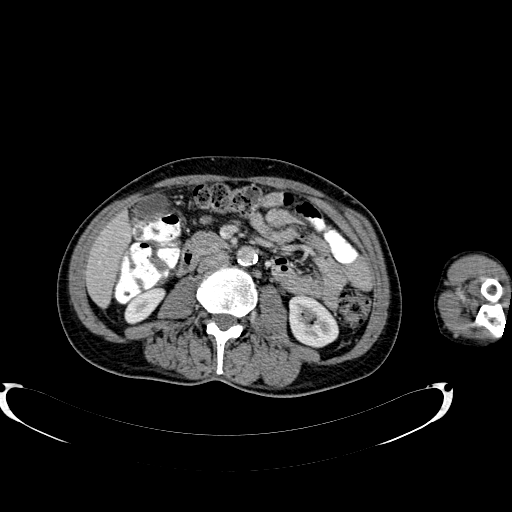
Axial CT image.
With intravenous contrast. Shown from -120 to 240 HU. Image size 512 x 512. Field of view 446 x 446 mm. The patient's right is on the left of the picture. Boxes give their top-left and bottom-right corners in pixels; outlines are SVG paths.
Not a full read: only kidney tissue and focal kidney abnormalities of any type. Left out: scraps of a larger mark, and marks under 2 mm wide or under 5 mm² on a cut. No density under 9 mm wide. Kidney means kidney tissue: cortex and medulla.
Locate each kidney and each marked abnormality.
Right kidney tissue: outline M158 288L166 289V296L163 298L154 311L139 323L135 324L128 323L125 318V311L132 300L136 296L149 290Z; the slice crosses its lower third. Left kidney tissue: outline M297 296L311 297L325 307L333 316L338 327L336 338L333 342H329L324 347L312 348L305 345L294 337L290 328L289 302L290 299Z, cut through its lower third.
No focal abnormality is marked in either kidney on this image.